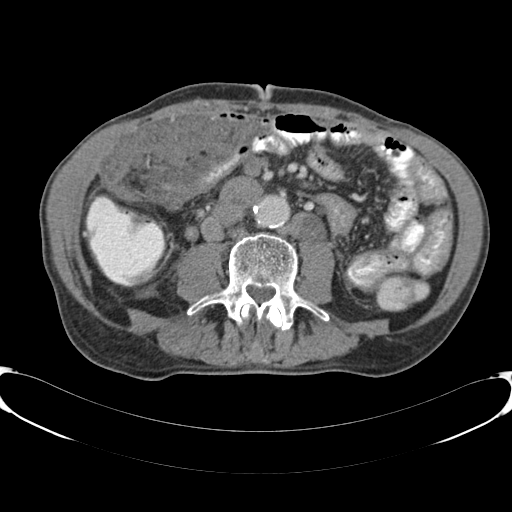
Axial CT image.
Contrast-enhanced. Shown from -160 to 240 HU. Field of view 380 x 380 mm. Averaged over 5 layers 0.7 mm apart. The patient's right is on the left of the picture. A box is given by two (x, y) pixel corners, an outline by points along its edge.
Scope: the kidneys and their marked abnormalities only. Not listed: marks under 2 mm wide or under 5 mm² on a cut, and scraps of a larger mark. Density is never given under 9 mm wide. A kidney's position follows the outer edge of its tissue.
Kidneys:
The slice lies below the level of the kidneys, by less than 3 cm; no kidney tissue is cut.